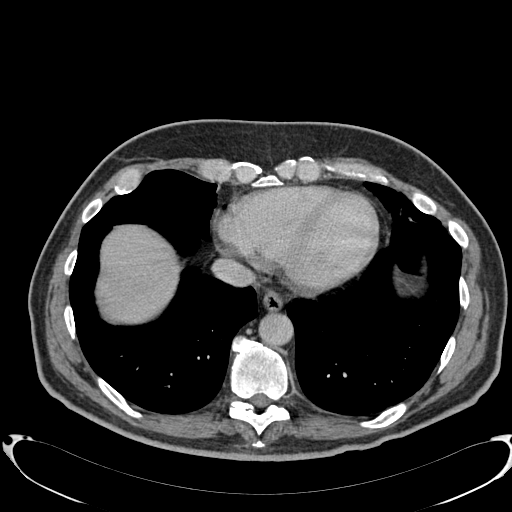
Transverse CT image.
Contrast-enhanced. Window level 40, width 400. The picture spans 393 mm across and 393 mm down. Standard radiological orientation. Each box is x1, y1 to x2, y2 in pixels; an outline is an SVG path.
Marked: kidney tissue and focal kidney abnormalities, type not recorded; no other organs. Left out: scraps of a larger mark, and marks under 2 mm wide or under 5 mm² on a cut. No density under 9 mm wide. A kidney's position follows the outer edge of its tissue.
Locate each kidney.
No kidney is on this slice, which lies roughly 8 cm above the level of the kidneys.
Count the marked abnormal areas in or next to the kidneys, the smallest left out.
None.